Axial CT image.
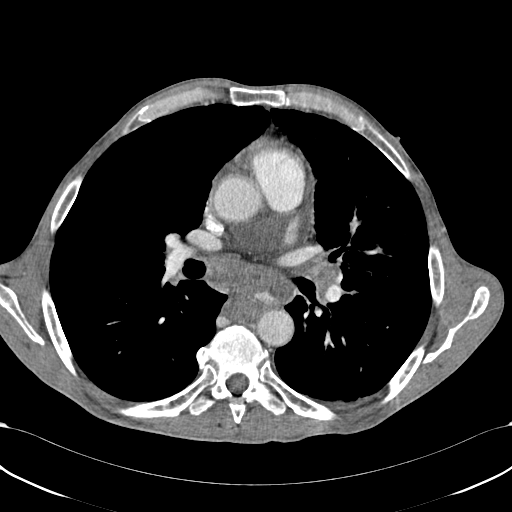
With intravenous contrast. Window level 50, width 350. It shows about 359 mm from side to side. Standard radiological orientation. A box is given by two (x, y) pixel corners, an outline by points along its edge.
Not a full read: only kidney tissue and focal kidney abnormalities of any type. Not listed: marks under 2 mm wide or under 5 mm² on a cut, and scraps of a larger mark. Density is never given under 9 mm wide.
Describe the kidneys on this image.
The slice lies above the level of the kidney, by roughly 18 cm; no kidney tissue is cut.